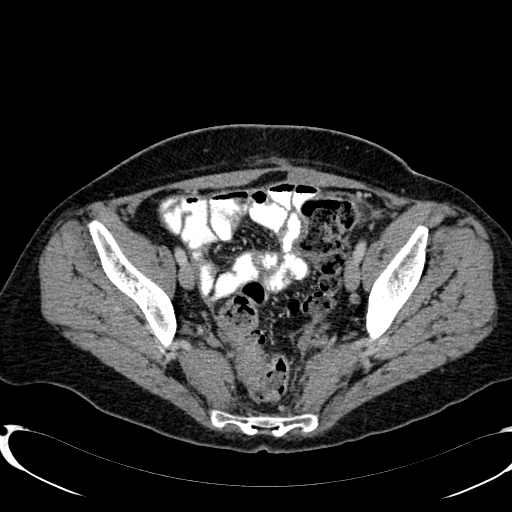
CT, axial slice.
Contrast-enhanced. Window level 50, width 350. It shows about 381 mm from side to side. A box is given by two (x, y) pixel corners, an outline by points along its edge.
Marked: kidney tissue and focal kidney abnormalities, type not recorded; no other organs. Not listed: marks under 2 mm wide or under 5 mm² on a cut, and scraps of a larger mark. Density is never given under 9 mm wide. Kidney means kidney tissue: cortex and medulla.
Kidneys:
This slice is roughly 10 cm below the level of the kidneys and shows no kidney.